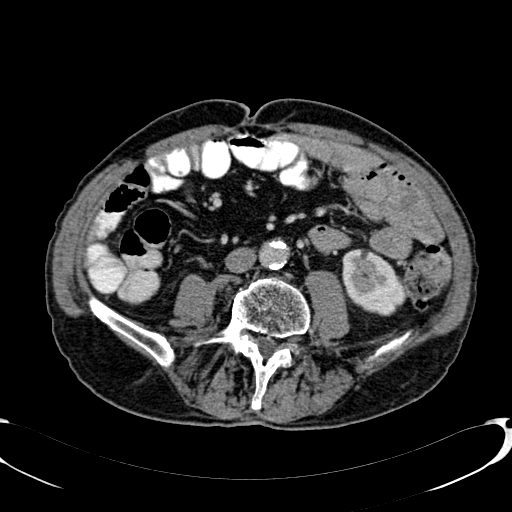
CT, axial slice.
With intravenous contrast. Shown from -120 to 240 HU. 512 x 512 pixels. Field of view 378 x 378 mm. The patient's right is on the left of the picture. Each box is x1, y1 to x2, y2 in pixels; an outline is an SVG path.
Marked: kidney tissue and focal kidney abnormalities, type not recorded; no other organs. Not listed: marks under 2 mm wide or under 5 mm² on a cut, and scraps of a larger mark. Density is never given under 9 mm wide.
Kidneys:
No right kidney on this image. The left renal parenchyma is at x1=341 y1=247 x2=410 y2=318; the slice crosses its lower pole.
| Finding | Site and notes | Size | Density | Location |
|---|---|---|---|---|
| lesion, left kidney | anterior part | 9 x 7 mm | - | x1=359 y1=247 x2=371 y2=261 |